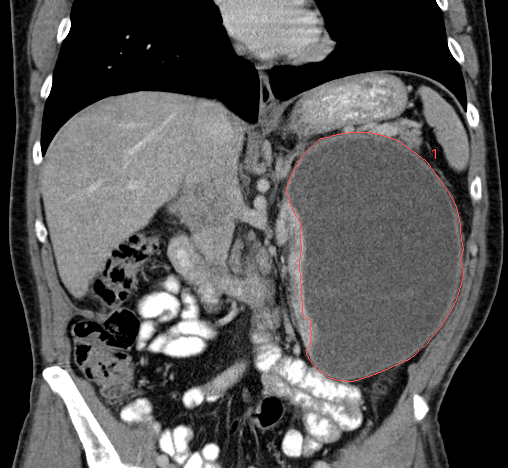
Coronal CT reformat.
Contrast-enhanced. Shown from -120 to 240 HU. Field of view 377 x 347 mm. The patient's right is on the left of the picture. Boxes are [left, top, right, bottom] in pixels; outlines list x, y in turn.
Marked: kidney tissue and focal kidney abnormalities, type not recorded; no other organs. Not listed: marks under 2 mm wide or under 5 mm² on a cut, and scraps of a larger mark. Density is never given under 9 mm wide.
No right kidney on this image. Left kidney tissue: outline [289, 196, 292, 205, 302, 222, 303, 253, 301, 260, 301, 269, 303, 281, 304, 313, 307, 317, 313, 320, 312, 328, 314, 332, 312, 338, 313, 342, 309, 349, 306, 348, 299, 320, 291, 300, 290, 274, 285, 263, 285, 249, 281, 248, 277, 233, 280, 211].
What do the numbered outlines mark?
1. The left kidney has an abnormality of 18.3 x 13.5 cm, average density 15 HU, close to water in density.